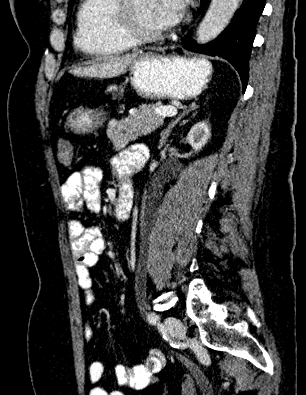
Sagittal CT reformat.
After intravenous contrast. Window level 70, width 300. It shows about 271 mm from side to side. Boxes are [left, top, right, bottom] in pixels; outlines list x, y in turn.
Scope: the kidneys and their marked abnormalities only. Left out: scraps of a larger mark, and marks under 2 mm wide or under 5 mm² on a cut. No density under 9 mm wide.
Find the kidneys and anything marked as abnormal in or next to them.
Left kidney [185, 118, 213, 155].
The left kidney shows no marked abnormality here.